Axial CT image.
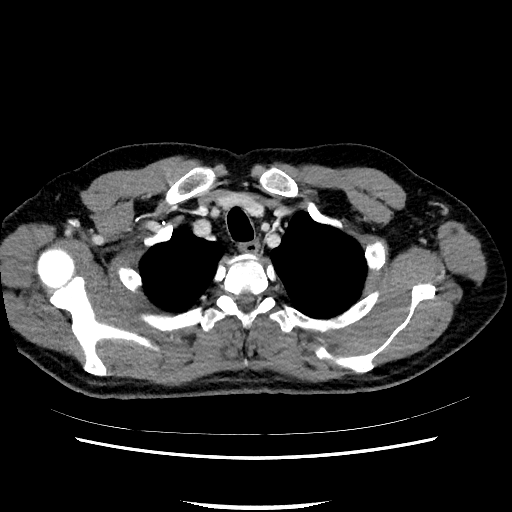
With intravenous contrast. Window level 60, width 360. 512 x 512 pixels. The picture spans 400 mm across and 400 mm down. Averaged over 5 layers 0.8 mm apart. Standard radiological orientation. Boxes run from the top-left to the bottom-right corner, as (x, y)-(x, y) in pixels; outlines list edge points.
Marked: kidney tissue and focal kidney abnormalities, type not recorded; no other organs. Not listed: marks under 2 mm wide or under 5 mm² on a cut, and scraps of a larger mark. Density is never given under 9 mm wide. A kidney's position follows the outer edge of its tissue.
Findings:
This slice is roughly 24 cm above the level of the kidneys and shows no kidney.